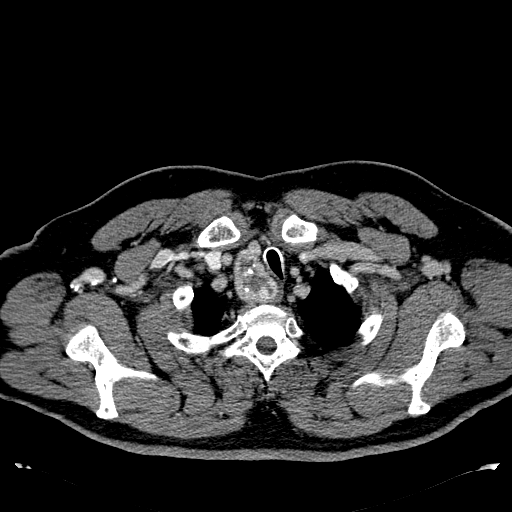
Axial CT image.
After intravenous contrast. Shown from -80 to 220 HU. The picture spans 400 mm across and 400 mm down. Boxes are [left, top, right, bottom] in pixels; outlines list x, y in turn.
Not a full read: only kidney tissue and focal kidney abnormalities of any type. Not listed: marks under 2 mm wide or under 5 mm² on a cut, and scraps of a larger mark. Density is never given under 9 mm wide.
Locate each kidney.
No kidney is on this slice, which lies about 26 cm above the level of the kidneys.
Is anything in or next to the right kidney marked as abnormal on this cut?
No.
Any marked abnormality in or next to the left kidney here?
No.